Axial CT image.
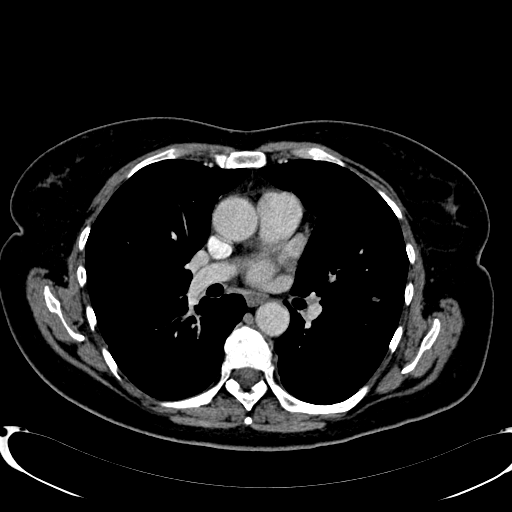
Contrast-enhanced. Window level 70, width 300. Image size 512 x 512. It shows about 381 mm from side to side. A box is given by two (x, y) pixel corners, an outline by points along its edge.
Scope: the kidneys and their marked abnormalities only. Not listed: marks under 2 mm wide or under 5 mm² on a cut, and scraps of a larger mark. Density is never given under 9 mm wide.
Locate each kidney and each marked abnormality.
This slice is about 13 cm above the level of the kidneys and shows no kidney.